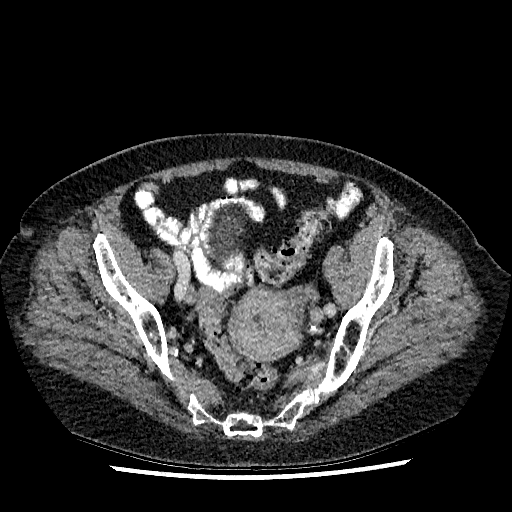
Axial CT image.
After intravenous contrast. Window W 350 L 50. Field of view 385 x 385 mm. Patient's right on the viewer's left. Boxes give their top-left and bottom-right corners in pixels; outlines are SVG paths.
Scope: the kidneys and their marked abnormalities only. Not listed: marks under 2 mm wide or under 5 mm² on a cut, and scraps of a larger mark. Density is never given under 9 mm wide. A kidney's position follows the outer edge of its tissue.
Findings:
The slice lies below the level of the kidneys, by roughly 12 cm; no kidney tissue is cut.